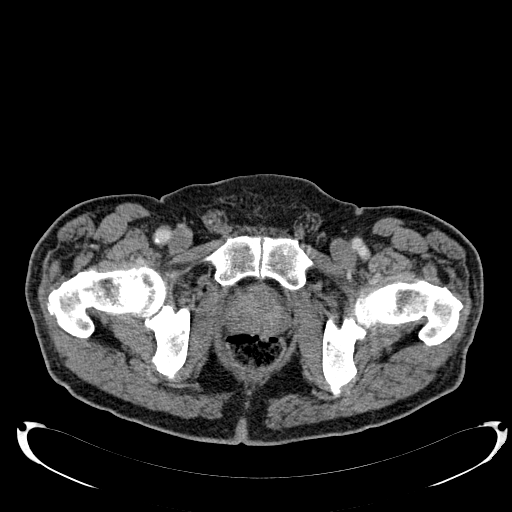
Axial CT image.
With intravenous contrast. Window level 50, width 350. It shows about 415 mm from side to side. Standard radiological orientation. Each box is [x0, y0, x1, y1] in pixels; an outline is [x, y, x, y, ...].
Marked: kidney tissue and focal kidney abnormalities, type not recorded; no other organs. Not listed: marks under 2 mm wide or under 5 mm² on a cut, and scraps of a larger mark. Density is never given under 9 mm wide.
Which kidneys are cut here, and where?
The slice lies below the level of the kidneys, by about 19 cm; no kidney tissue is cut.
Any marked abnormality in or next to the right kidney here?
No.
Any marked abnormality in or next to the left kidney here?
No.